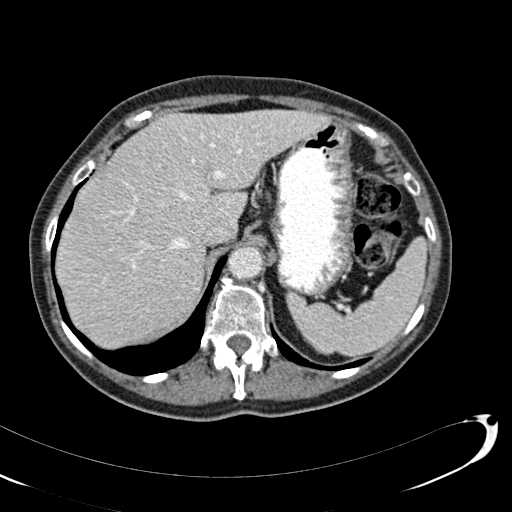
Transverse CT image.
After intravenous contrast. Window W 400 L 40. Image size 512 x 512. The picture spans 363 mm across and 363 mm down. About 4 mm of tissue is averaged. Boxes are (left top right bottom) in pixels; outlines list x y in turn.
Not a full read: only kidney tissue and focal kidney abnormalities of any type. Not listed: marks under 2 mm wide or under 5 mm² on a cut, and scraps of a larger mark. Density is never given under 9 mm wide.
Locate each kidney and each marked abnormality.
No kidney is on this slice, which lies less than 3 cm above the level of the kidneys.